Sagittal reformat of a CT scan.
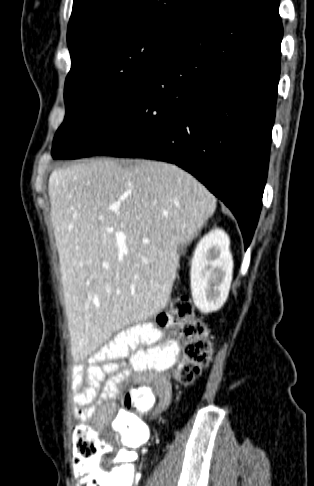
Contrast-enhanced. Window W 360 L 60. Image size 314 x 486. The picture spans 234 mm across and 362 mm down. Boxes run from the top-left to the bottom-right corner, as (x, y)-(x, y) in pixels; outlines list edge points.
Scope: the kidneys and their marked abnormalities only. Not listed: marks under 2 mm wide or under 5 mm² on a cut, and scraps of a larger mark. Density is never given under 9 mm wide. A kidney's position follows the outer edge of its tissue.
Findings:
Right kidney (189, 228)-(235, 314).
No focal abnormality is marked in the right kidney on this image.